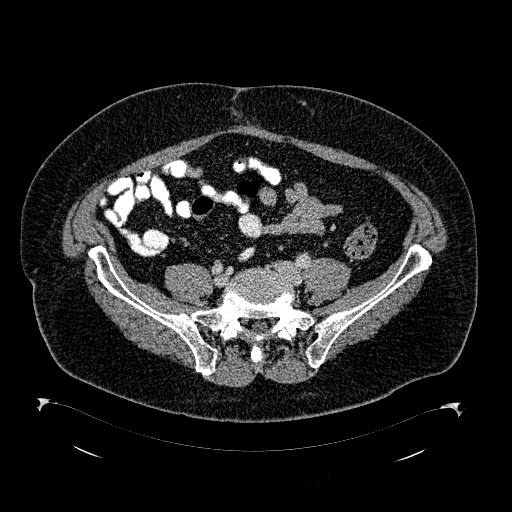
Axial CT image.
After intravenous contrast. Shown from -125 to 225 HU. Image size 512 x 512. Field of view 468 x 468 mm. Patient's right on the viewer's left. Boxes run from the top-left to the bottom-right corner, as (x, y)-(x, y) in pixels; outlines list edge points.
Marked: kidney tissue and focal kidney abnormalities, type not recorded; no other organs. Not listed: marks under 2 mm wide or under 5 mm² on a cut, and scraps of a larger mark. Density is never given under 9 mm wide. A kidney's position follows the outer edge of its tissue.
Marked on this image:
No kidney is on this slice, which lies roughly 9 cm below the level of the kidneys.